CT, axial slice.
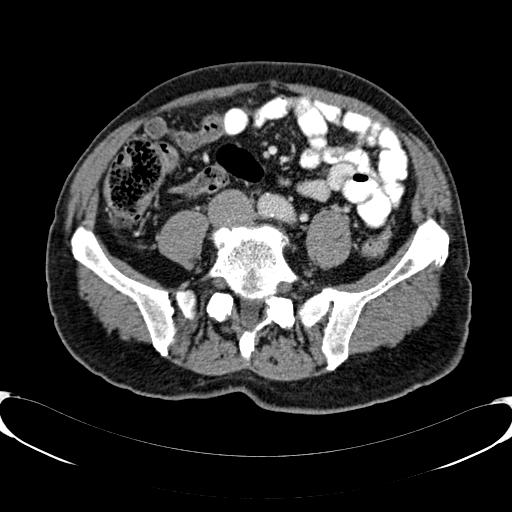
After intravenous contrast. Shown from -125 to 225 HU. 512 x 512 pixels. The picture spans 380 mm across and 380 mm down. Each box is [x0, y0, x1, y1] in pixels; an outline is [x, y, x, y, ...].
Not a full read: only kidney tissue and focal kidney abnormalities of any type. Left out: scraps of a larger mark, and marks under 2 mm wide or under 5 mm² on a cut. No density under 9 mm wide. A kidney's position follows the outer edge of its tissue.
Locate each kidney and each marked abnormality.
The slice lies below the level of the kidneys, by roughly 4 cm; no kidney tissue is cut.